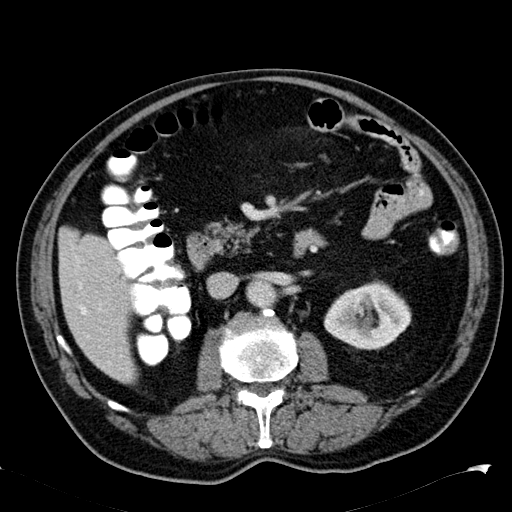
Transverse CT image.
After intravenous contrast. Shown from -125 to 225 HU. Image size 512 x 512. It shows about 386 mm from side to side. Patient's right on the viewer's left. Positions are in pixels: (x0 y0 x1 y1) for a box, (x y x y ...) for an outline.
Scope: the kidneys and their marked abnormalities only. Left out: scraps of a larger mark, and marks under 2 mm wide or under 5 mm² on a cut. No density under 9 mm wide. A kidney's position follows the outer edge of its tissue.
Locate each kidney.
The right kidney is absent. Left kidney tissue: (323 281 413 351), at the level of its upper third.
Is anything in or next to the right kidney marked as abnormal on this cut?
No.
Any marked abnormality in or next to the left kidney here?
No. The left kidney shows no marked focal abnormality here.